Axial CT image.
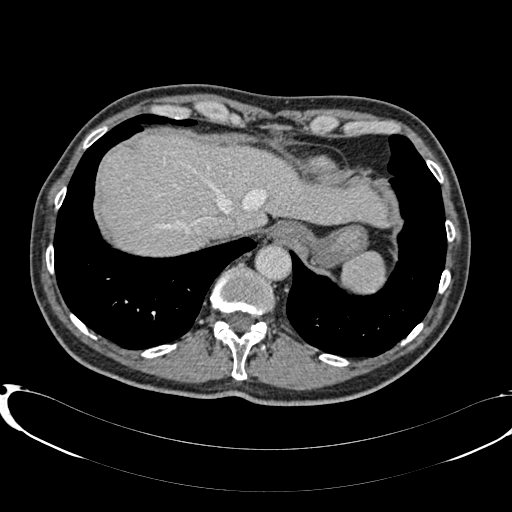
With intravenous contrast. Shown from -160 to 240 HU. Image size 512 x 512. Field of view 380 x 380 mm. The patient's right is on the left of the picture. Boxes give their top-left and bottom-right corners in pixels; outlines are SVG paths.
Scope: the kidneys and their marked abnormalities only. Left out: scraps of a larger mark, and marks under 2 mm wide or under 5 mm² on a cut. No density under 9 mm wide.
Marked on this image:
This slice is about 8 cm above the level of the kidney and shows no kidney.